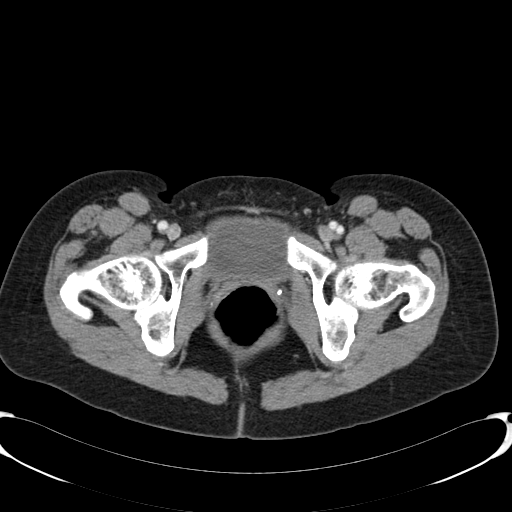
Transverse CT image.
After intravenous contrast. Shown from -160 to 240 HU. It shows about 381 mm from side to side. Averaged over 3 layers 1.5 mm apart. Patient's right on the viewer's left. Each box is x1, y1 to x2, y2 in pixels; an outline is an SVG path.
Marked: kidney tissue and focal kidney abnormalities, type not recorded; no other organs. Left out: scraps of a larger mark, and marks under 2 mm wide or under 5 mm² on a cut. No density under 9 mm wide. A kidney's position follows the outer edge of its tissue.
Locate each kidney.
No kidney is on this slice, which lies roughly 19 cm below the level of the kidneys.
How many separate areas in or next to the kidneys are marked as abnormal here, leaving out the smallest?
None.